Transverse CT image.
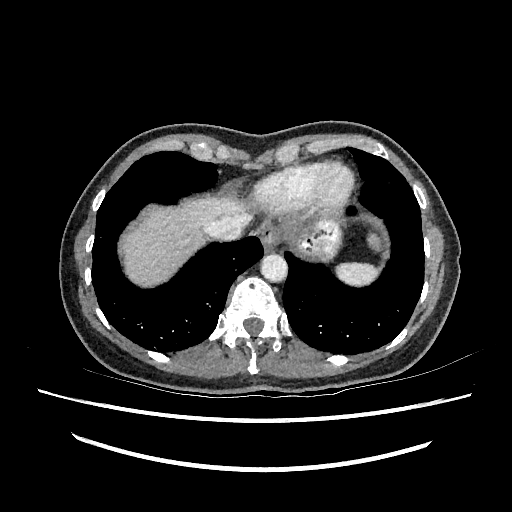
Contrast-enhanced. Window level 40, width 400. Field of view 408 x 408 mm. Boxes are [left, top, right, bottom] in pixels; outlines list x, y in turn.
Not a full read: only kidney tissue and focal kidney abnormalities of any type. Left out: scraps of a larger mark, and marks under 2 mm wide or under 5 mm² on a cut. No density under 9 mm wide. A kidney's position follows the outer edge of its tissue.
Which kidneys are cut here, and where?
No kidney is on this slice, which lies roughly 3 cm above the level of the kidneys.
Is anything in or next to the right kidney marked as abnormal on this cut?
No.
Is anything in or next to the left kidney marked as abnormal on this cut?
No.